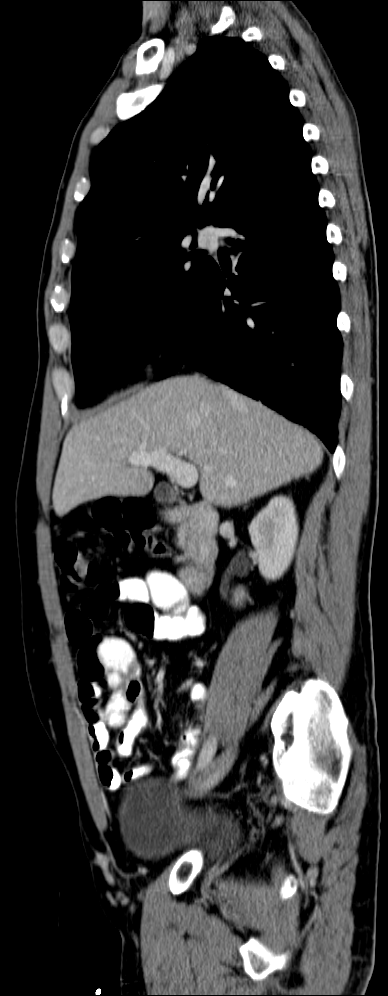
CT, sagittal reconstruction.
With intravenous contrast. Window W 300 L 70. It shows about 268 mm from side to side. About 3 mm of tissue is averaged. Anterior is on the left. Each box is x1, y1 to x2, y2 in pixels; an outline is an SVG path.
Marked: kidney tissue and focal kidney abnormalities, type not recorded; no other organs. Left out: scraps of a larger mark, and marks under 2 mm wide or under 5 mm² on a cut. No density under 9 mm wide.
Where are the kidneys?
Right kidney tissue: in two parts, x1=231 y1=586 x2=246 y2=607 and outline M280 495L290 498L293 503L295 513L297 516L298 535L293 551V556L286 571L280 577L274 580H266L260 571L259 552L251 540L249 525L275 497Z.
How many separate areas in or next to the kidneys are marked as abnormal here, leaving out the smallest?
None.
No focal abnormality is marked in the right kidney on this image.